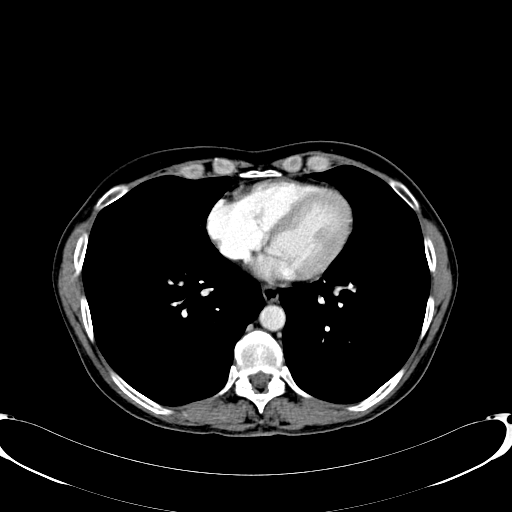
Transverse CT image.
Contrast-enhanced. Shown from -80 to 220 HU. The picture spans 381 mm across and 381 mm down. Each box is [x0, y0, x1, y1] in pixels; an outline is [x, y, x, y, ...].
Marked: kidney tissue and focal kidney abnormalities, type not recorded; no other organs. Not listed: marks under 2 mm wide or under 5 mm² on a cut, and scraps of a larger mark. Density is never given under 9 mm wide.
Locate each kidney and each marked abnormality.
This slice is about 8 cm above the level of the kidneys and shows no kidney.